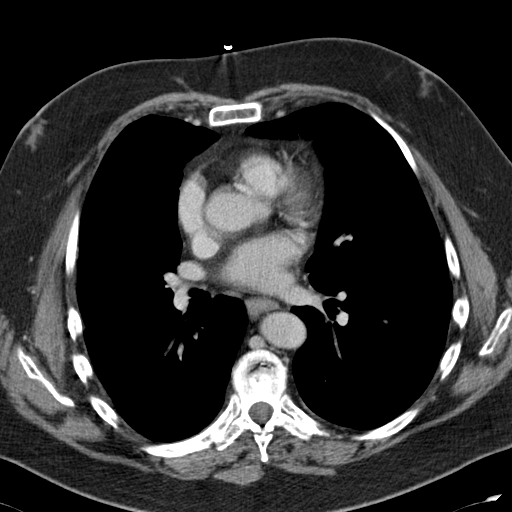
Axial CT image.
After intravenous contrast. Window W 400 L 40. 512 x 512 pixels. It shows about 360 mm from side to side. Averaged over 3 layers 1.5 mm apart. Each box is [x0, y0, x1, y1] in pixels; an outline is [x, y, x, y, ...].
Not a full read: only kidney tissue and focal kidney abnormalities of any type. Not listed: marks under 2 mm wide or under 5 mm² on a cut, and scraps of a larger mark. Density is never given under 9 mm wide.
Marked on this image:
No kidney is on this slice, which lies roughly 13 cm above the level of the kidneys.